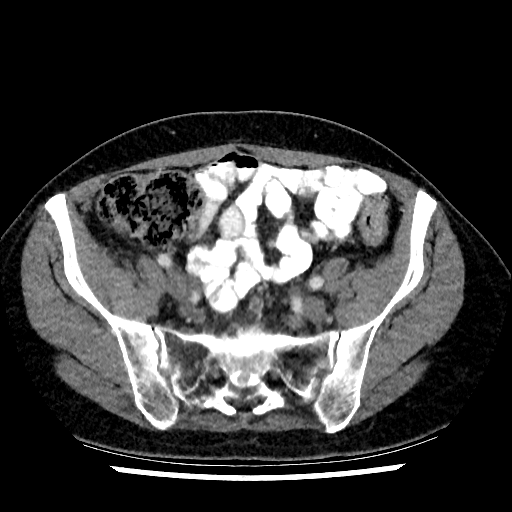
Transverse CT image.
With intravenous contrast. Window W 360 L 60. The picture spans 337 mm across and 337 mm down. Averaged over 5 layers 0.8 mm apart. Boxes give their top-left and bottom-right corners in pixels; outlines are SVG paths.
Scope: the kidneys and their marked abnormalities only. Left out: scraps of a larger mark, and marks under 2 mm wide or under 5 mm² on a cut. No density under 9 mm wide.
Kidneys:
The slice lies below the level of the kidneys, by about 9 cm; no kidney tissue is cut.